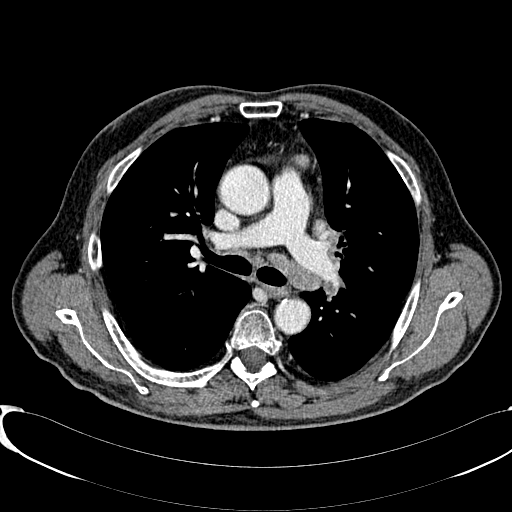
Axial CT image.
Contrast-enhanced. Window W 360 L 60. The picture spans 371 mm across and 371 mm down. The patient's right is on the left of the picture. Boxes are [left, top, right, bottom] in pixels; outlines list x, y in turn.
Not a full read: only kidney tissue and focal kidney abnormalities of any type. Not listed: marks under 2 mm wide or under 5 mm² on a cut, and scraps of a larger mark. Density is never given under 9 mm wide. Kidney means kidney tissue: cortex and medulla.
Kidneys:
This slice is roughly 15 cm above the level of the kidneys and shows no kidney.